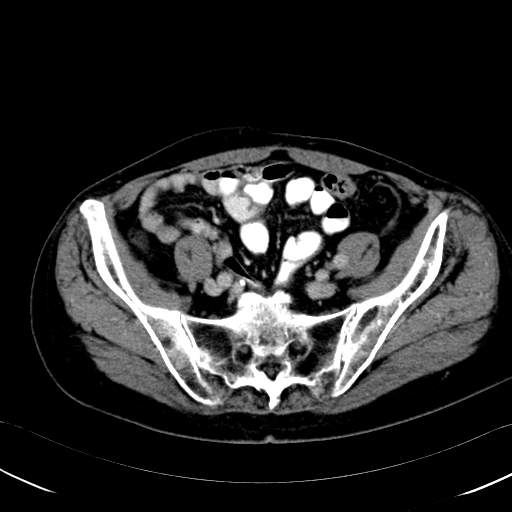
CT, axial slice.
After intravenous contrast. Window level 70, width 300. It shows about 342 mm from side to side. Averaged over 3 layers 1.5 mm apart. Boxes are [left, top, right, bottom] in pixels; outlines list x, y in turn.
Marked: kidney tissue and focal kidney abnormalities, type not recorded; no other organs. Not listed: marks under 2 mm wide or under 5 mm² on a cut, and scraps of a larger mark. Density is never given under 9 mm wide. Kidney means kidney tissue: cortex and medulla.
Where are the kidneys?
No kidney is on this slice, which lies roughly 6 cm below the level of the kidneys.
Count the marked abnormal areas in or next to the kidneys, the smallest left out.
None.